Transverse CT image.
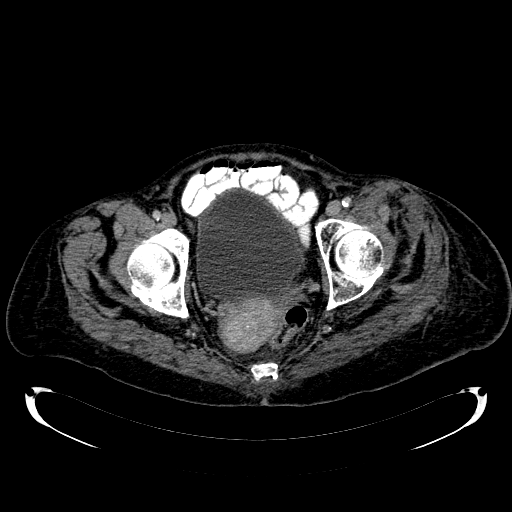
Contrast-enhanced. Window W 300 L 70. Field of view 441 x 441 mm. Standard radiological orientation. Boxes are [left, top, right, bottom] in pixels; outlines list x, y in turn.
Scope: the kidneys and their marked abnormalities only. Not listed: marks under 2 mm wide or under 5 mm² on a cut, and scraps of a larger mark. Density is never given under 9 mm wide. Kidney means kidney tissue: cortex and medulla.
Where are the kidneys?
No kidney is on this slice, which lies roughly 10 cm below the level of the kidneys.
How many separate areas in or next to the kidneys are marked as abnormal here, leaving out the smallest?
None.